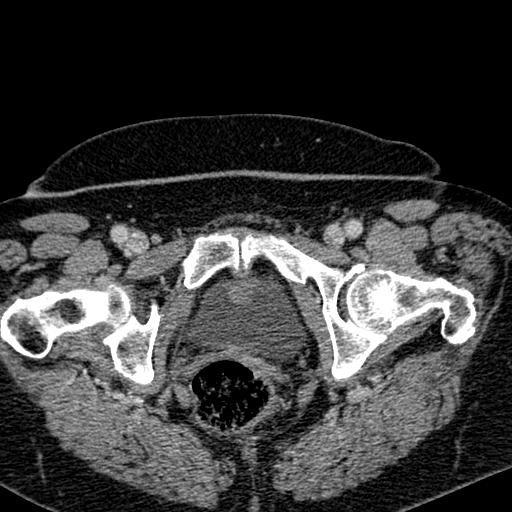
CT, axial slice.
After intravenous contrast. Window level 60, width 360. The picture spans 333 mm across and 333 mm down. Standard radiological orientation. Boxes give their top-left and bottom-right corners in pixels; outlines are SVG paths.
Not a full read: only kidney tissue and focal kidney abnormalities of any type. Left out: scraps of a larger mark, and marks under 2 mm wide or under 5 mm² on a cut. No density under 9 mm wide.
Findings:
The slice lies below the level of the kidneys, by about 17 cm; no kidney tissue is cut.